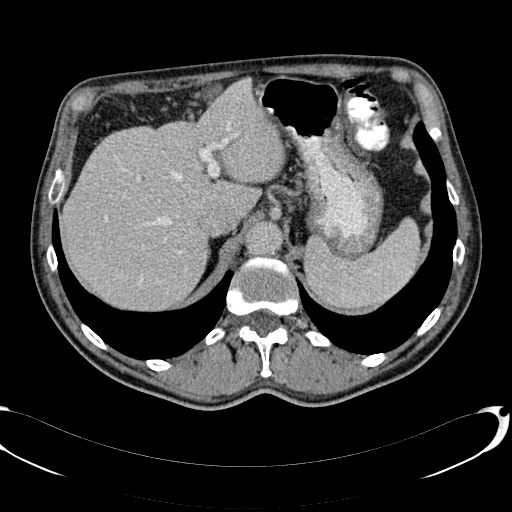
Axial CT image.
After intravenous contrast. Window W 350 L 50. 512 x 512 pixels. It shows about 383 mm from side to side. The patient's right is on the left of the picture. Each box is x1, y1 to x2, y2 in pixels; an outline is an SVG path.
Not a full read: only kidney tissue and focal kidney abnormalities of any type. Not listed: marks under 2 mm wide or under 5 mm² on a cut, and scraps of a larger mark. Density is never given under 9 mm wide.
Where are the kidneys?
This slice is less than 3 cm above the level of the kidneys and shows no kidney.
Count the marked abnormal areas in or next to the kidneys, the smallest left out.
None.